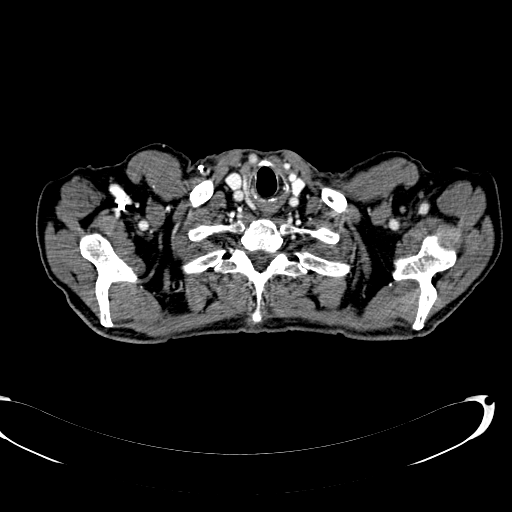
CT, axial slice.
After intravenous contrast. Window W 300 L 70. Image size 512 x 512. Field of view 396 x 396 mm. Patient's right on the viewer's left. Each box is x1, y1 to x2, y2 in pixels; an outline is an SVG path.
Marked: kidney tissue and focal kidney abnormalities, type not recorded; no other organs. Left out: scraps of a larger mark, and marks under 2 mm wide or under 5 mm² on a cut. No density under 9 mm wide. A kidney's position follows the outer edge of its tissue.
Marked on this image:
No kidney is on this slice, which lies roughly 27 cm above the level of the kidney.